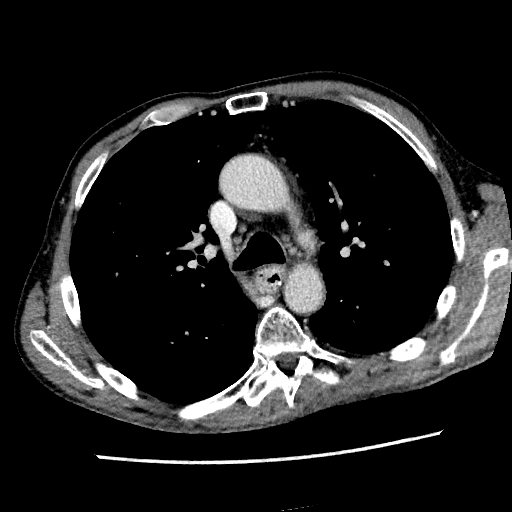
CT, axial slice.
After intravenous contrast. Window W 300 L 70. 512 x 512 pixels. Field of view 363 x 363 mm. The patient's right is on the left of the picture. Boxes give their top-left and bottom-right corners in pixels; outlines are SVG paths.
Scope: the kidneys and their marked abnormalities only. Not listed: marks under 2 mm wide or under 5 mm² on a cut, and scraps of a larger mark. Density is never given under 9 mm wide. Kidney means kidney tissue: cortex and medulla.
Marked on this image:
The slice lies above the level of the kidneys, by about 13 cm; no kidney tissue is cut.